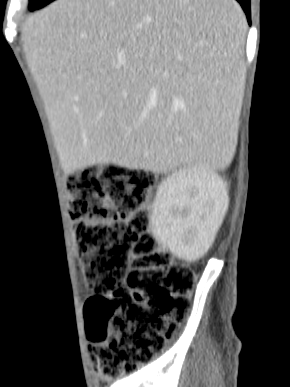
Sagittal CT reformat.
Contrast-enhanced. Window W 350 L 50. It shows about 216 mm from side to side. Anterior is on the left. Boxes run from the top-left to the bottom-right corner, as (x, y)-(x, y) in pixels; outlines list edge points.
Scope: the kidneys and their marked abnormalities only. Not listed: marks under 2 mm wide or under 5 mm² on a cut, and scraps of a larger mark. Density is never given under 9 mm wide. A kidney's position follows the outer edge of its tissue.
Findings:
Right kidney tissue: outline (194, 165) (213, 166) (212, 168) (222, 177) (227, 187) (228, 205) (226, 214) (219, 227) (215, 240) (210, 248) (200, 258) (192, 262) (186, 262) (178, 258) (167, 248) (163, 247) (156, 239) (153, 233) (152, 226) (153, 202) (163, 180) (174, 173) (189, 169).
No focal abnormality is recorded in the right kidney on this cut.